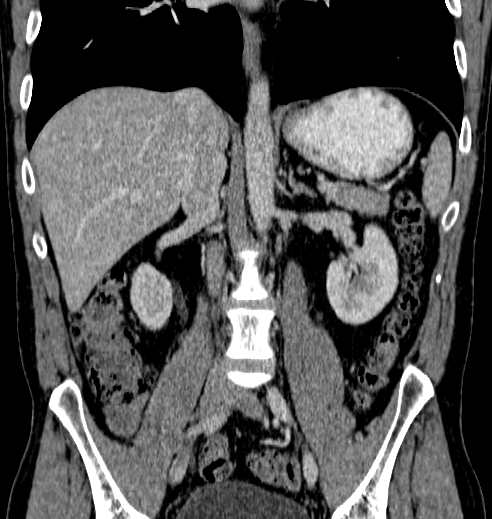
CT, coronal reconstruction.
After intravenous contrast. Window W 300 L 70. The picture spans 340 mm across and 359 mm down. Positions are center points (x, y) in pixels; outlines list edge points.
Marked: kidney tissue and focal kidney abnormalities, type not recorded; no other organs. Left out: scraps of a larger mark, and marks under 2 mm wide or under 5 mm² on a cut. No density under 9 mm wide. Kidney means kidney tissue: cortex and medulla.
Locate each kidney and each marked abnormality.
Right kidney tissue: outline (145, 263) (148, 265) (152, 265) (160, 273) (166, 276) (171, 283) (172, 289) (172, 306) (170, 315) (167, 321) (161, 327) (156, 328) (154, 330) (146, 327) (141, 321) (138, 313) (133, 307) (131, 297) (131, 291) (134, 283) (134, 274) (138, 267). Left kidney tissue: outline (369, 223) (378, 224) (387, 236) (390, 246) (393, 248) (393, 253) (397, 259) (396, 266) (398, 271) (398, 282) (397, 288) (389, 301) (376, 315) (360, 325) (353, 325) (351, 323) (345, 323) (337, 315) (336, 311) (329, 301) (329, 293) (326, 282) (327, 271) (330, 266) (330, 263) (346, 258) (351, 264) (354, 264) (357, 267) (352, 274) (355, 277) (356, 277) (359, 273) (362, 272) (363, 268) (361, 264) (353, 263) (349, 259) (352, 257) (355, 247) (363, 246) (365, 242) (366, 230) (368, 228) (366, 224).
No focal abnormality is marked in either kidney on this image.